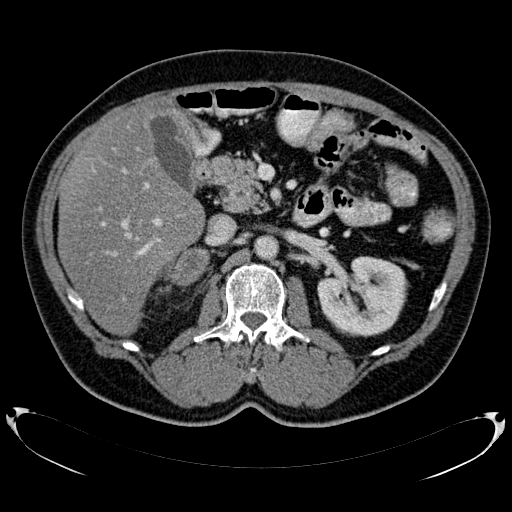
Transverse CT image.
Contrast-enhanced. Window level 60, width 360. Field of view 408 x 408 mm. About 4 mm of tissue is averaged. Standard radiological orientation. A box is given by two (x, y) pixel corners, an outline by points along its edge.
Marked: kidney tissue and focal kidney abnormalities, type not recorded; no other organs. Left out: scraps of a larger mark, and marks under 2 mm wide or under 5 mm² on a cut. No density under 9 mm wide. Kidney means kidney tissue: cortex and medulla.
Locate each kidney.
No right kidney on this image. Left kidney tissue: outline (359, 257) (373, 257) (393, 265) (400, 272) (402, 270) (402, 274) (406, 285) (403, 304) (398, 318) (387, 330) (380, 331) (372, 335) (356, 334) (339, 327) (324, 312) (318, 294) (318, 287) (322, 283) (320, 281) (337, 280) (341, 282) (340, 295) (343, 301) (355, 311) (362, 310) (365, 306) (365, 301) (362, 295) (362, 285) (355, 280) (355, 272) (353, 272) (351, 268) (352, 262) (355, 260) (354, 259).
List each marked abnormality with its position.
The left kidney shows no marked abnormality here.